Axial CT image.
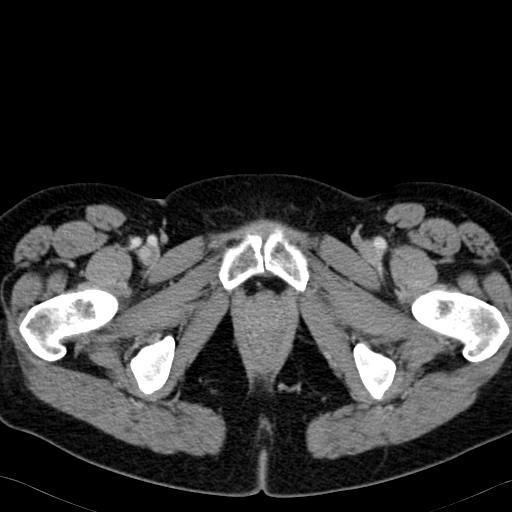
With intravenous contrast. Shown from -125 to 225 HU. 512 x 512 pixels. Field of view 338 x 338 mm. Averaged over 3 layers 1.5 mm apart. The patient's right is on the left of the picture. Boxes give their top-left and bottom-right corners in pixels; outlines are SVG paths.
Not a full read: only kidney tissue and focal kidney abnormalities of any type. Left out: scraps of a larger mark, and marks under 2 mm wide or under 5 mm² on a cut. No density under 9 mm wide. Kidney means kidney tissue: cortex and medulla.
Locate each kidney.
The slice lies below the level of the kidneys, by about 19 cm; no kidney tissue is cut.
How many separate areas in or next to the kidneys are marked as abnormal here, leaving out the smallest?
None.